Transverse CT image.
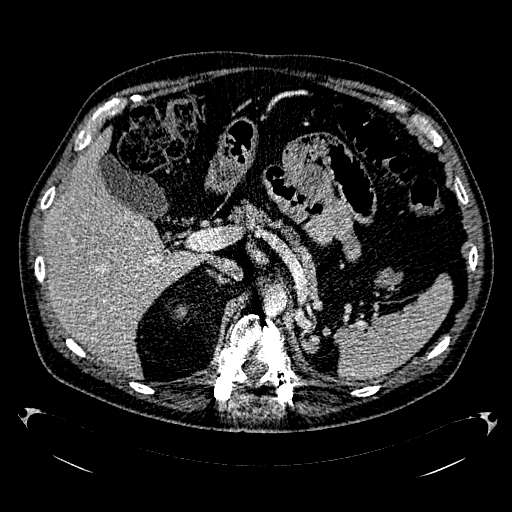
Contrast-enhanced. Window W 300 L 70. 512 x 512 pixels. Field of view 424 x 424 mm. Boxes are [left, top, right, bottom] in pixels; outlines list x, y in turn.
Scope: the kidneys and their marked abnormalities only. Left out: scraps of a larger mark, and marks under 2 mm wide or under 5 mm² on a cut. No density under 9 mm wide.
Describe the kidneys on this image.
Right kidney [165, 300, 191, 319]; the slice crosses its upper pole. No left kidney on this image.
No lesion is recorded in the right kidney on this cut.